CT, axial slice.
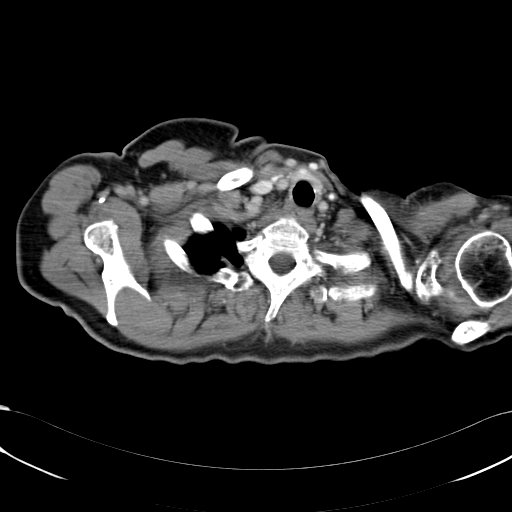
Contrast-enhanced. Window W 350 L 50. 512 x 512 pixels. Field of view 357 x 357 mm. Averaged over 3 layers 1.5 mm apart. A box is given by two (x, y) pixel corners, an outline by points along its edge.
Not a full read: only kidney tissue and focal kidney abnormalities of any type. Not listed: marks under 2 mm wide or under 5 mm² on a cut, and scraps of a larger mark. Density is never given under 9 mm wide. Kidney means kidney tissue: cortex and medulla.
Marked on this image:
The slice lies above the level of the kidneys, by roughly 27 cm; no kidney tissue is cut.